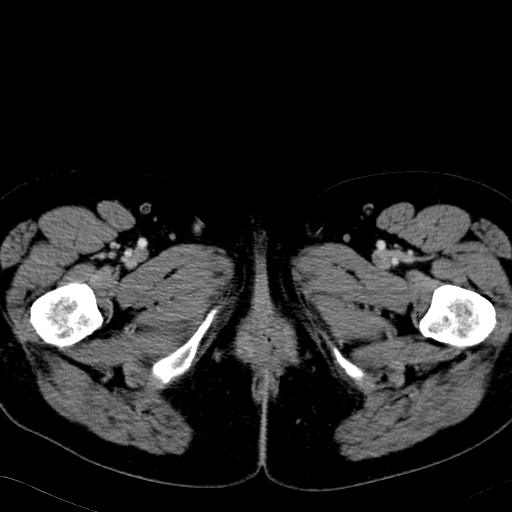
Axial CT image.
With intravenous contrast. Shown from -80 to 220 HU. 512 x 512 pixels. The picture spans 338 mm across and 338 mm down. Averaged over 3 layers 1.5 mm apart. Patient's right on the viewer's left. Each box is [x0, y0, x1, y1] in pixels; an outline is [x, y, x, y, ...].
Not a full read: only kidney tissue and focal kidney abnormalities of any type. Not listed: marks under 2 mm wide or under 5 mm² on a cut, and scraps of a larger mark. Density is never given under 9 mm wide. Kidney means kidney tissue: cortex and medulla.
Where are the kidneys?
This slice is about 22 cm below the level of the kidneys and shows no kidney.
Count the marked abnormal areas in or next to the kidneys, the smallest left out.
None.